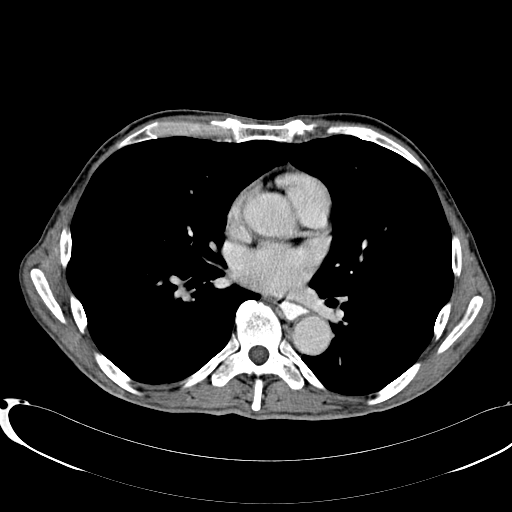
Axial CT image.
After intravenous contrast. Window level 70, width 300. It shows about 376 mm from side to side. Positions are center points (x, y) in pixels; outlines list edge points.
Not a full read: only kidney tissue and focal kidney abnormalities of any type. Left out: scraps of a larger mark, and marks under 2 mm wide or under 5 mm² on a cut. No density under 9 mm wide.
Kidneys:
No kidney is on this slice, which lies roughly 11 cm above the level of the kidneys.